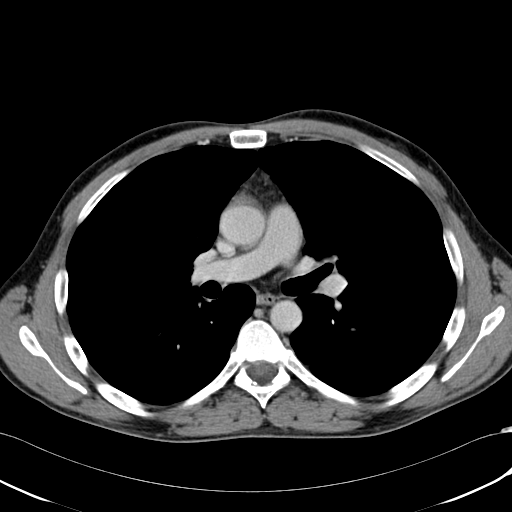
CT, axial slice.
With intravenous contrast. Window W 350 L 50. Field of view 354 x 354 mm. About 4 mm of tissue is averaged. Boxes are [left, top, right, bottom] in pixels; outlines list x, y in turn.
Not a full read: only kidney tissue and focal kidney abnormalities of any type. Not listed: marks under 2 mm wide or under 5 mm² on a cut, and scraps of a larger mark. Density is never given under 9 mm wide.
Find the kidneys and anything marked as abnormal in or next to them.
The slice lies above the level of the kidneys, by roughly 17 cm; no kidney tissue is cut.